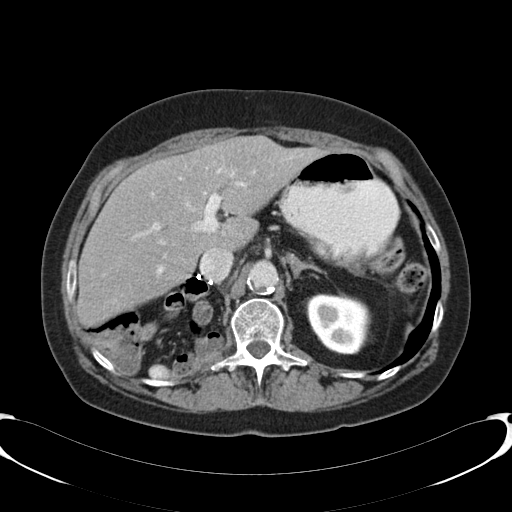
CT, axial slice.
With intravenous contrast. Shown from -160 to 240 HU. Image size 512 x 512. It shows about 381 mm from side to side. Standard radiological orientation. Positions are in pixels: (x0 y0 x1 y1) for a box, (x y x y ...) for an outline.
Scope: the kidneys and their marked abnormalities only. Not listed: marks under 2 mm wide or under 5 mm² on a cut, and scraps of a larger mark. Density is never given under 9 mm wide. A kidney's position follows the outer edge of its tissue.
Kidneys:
The right kidney is not seen on this cut. Left kidney tissue: (306 292 370 355); the slice crosses its upper third.
No focal abnormality is marked in the left kidney on this image.